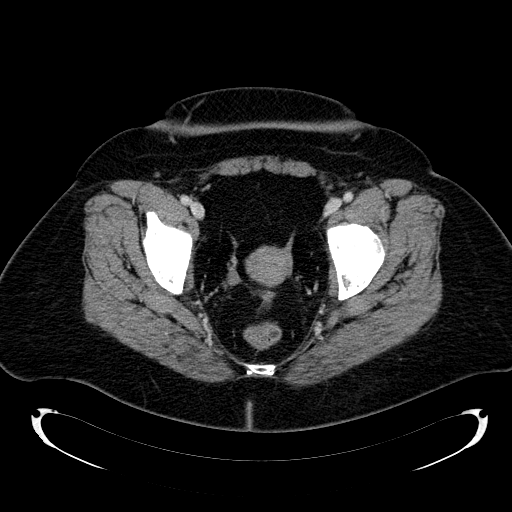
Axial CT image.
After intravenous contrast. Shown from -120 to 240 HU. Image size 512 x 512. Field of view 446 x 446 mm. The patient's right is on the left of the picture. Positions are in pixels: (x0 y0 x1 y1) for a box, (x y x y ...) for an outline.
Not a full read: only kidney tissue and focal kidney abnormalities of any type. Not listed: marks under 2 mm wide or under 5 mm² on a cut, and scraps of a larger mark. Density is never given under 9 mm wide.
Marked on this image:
This slice is roughly 13 cm below the level of the kidneys and shows no kidney.